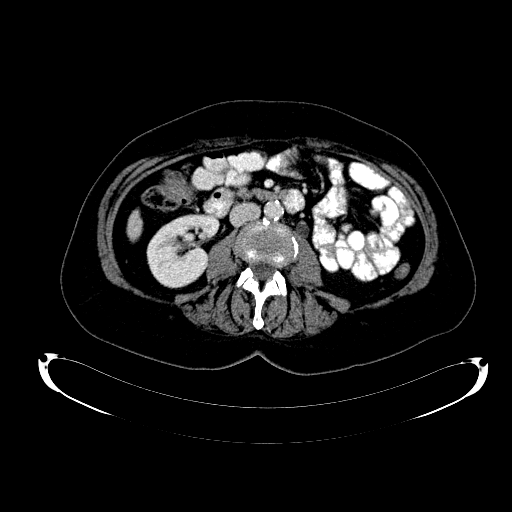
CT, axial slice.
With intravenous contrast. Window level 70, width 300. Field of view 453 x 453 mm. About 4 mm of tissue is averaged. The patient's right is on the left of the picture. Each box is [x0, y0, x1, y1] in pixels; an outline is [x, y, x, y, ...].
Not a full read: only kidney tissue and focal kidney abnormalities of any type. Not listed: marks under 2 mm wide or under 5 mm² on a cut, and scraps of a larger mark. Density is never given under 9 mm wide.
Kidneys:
Right kidney tissue: [145, 213, 222, 289]; the slice crosses its middle third. The left kidney is not seen on this cut.
No lesion is recorded in the right kidney on this cut.